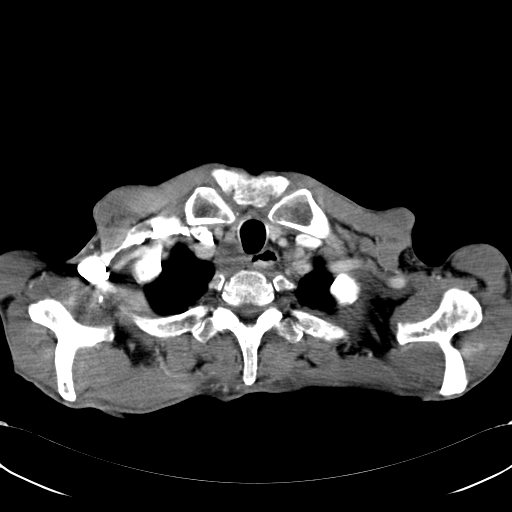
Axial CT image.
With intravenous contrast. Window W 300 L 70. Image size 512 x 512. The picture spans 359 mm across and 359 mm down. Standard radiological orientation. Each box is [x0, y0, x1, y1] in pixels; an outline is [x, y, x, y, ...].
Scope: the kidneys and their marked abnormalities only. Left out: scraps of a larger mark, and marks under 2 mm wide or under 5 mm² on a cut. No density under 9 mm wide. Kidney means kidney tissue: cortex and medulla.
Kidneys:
No kidney is on this slice, which lies roughly 30 cm above the level of the kidney.